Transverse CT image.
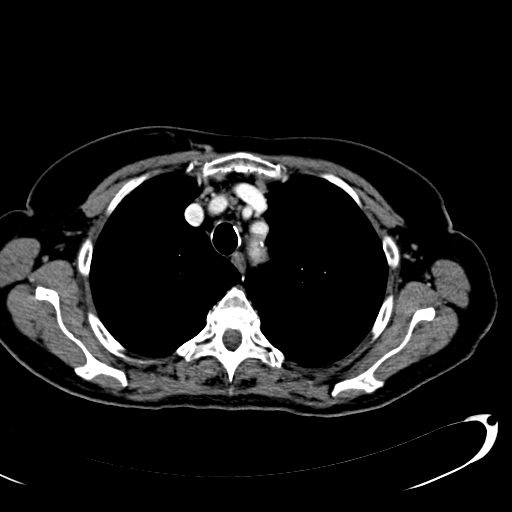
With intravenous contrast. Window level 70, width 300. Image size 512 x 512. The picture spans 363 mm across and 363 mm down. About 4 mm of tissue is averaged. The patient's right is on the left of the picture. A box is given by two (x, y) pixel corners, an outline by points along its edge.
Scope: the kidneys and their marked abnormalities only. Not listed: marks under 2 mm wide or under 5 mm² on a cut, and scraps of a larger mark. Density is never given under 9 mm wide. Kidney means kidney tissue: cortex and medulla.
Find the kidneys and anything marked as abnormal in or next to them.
This slice is about 21 cm above the level of the kidneys and shows no kidney.